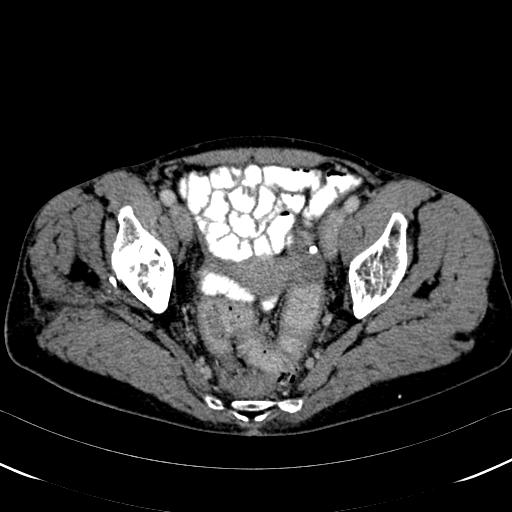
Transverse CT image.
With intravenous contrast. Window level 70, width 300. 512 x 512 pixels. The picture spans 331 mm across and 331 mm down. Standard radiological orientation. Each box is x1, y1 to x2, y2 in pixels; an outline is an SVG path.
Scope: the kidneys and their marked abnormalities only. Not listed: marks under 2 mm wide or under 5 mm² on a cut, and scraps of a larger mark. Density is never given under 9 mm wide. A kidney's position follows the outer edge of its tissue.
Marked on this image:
The slice lies below the level of the kidneys, by about 7 cm; no kidney tissue is cut.